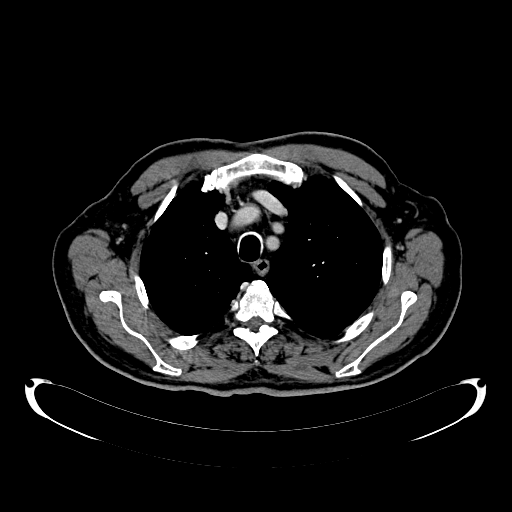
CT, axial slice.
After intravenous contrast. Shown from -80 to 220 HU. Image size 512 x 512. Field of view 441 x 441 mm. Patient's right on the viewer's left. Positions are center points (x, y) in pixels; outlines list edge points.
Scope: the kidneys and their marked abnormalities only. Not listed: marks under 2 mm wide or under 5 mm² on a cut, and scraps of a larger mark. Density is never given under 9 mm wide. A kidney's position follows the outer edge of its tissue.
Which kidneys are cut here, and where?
No kidney is on this slice, which lies roughly 22 cm above the level of the kidneys.
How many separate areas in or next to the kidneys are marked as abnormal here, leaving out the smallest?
None.